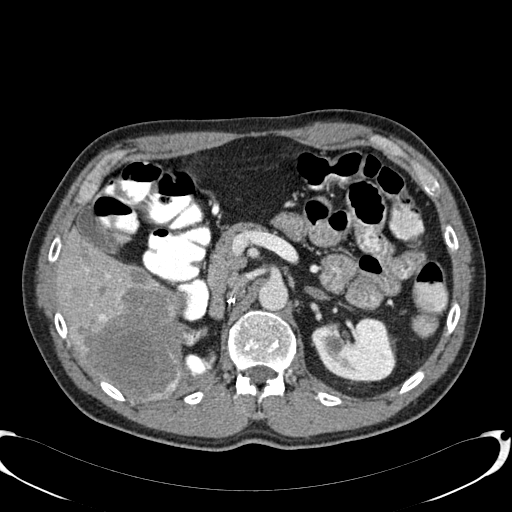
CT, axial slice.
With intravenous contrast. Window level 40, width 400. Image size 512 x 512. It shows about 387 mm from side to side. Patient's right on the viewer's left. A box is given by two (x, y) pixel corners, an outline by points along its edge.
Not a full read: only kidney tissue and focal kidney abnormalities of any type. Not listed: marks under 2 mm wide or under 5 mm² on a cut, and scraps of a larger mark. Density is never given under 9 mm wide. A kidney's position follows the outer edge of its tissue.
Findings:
There is no right kidney. Left kidney tissue: outline (365, 319) (377, 320) (384, 324) (386, 334) (388, 335) (390, 348) (392, 349) (394, 360) (396, 361) (394, 364) (393, 372) (388, 377) (378, 381) (355, 381) (349, 380) (348, 378) (337, 376) (336, 374) (332, 373) (321, 361) (319, 354) (316, 351) (314, 342) (312, 341) (312, 333) (315, 329) (323, 327) (324, 325) (336, 324) (340, 337) (336, 335) (327, 335) (325, 343) (326, 346) (329, 348) (331, 352) (337, 353) (341, 350) (342, 347) (346, 347) (347, 345) (352, 345) (356, 343) (355, 332) (357, 324) (361, 320), cut through its middle third.
The left kidney has a focal abnormality of 16 x 12 mm, medial part, at (324, 334)-(343, 354); about 30 HU inside, darker than the nearby kidney tissue (about 150 HU).